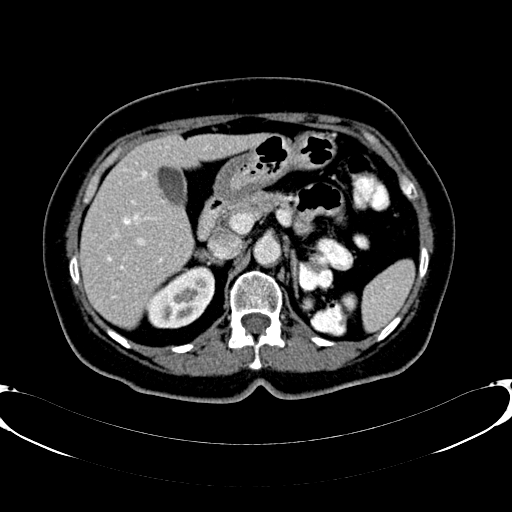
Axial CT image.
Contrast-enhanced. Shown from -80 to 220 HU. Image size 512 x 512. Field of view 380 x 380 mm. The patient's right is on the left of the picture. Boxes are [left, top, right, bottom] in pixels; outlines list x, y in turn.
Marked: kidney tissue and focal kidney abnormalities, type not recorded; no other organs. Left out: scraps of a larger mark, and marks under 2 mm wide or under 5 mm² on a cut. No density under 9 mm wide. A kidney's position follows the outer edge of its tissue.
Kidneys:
Right kidney [145, 264, 217, 331], cut through its upper pole. No left kidney on this image.
No focal lesion is recorded in the right kidney on this cut.